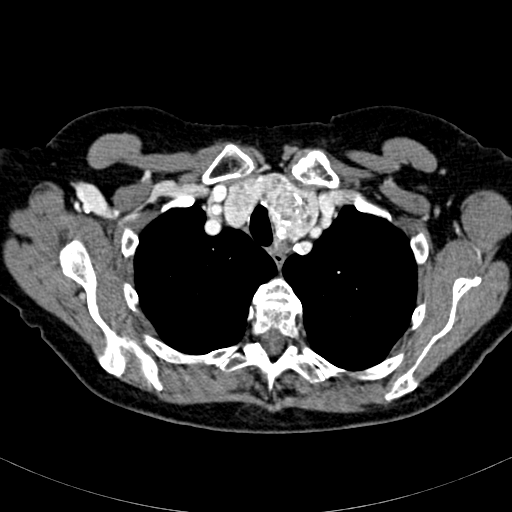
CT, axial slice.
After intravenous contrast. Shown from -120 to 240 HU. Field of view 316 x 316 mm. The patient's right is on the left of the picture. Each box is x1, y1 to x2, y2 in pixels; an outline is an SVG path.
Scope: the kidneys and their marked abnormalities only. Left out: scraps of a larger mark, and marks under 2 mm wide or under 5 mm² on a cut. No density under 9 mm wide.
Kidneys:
This slice is roughly 16 cm above the level of the kidneys and shows no kidney.